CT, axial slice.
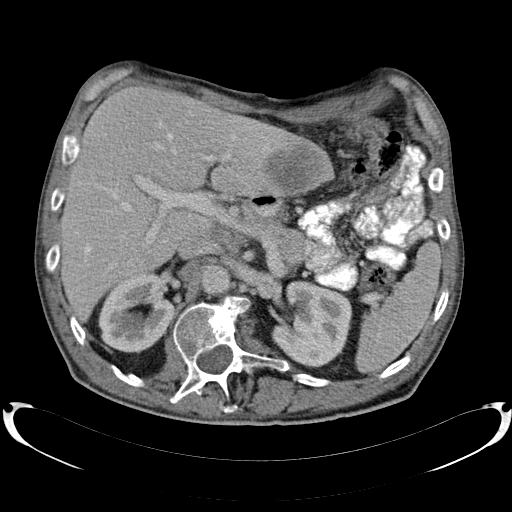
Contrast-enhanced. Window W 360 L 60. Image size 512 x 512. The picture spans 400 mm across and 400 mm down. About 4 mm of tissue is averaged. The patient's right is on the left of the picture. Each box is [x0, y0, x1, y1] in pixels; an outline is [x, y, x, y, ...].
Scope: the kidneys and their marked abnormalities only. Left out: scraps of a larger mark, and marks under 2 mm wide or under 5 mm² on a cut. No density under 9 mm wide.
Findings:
Right kidney [97, 272, 176, 354]. Left kidney tissue: [271, 280, 354, 368], cut through its middle third.
No focal abnormality is recorded in either kidney on this cut.